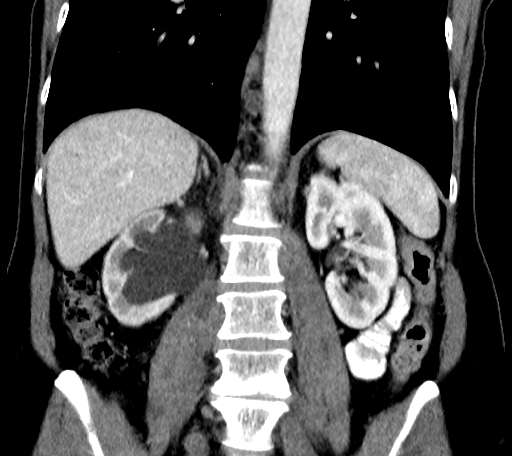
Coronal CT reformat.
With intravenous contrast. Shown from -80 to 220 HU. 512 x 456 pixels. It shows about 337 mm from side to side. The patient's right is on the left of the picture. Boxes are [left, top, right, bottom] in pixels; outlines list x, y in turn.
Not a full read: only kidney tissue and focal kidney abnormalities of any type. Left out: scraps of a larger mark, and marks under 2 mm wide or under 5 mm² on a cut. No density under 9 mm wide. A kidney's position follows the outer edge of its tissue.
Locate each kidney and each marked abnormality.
Right kidney [100, 208, 177, 329]. Left kidney tissue: [305, 173, 400, 331].
No focal abnormality is marked in either kidney on this image.